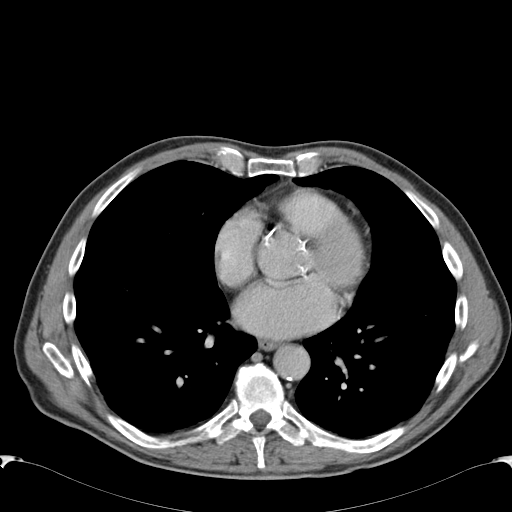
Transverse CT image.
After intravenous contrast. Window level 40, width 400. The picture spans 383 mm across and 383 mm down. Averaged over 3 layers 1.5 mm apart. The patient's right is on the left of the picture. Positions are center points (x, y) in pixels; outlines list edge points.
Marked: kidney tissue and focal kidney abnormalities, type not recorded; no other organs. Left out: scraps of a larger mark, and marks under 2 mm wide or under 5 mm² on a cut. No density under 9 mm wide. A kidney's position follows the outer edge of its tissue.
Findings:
No kidney is on this slice, which lies roughly 9 cm above the level of the kidneys.